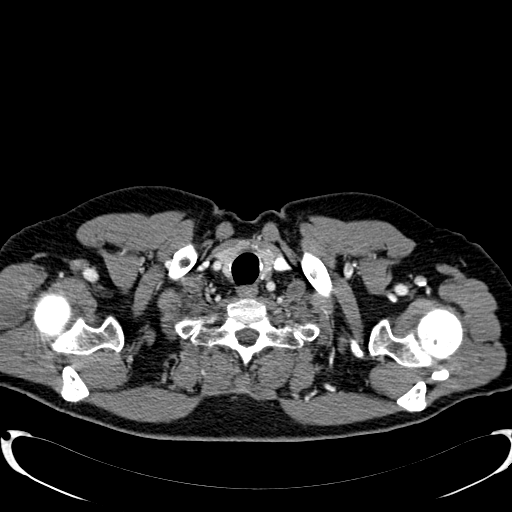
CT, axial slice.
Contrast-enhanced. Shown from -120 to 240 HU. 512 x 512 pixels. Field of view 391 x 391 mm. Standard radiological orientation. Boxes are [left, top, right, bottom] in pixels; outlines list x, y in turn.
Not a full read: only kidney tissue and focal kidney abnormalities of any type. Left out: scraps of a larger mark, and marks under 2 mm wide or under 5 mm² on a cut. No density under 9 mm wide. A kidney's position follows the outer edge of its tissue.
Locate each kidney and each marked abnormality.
The slice lies above the level of the kidney, by roughly 32 cm; no kidney tissue is cut.